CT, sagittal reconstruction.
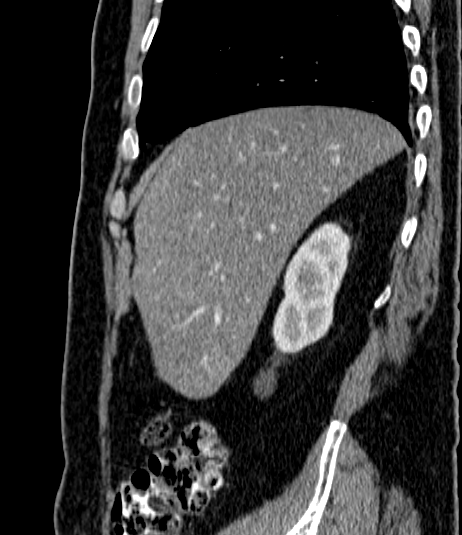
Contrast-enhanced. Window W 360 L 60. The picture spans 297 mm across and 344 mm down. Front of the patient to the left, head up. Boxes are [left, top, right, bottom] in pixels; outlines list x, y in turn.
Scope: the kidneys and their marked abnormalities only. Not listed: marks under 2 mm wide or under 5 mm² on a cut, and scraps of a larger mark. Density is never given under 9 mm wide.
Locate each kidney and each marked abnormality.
Right kidney tissue: outline [323, 222, 337, 222, 348, 236, 348, 239, 351, 241, 352, 247, 349, 259, 346, 263, 346, 265, 348, 268, 344, 270, 343, 278, 339, 286, 340, 289, 335, 294, 335, 301, 331, 312, 331, 324, 327, 328, 323, 336, 315, 343, 312, 343, 301, 350, 298, 350, 293, 353, 286, 353, 283, 352, 275, 343, 274, 329, 276, 315, 281, 305, 281, 301, 286, 297, 286, 289, 284, 286, 287, 277, 288, 267, 292, 262, 291, 260, 297, 253, 300, 244, 309, 237, 319, 224].
- Abnormality of the right kidney, lower third, 18 x 14 mm, at [252, 372, 279, 398]; separate from the kidney tissue on this cut, joined to it elsewhere; average density 10 HU, near water density.